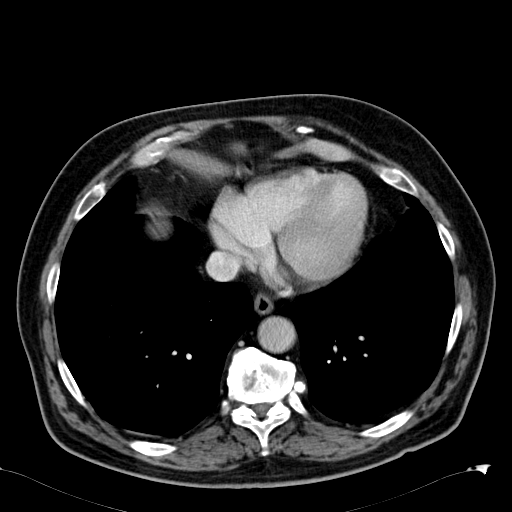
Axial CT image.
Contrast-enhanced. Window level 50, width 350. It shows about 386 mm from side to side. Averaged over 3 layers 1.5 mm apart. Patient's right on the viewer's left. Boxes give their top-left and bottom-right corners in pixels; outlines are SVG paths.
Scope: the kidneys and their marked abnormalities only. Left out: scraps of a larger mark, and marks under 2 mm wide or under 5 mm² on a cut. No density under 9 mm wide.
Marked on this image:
No kidney is on this slice, which lies roughly 9 cm above the level of the kidney.